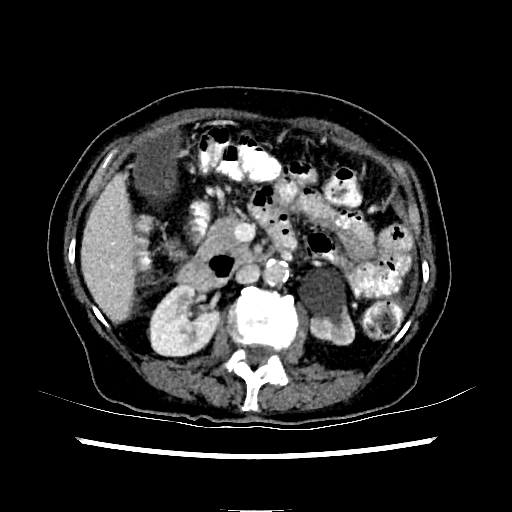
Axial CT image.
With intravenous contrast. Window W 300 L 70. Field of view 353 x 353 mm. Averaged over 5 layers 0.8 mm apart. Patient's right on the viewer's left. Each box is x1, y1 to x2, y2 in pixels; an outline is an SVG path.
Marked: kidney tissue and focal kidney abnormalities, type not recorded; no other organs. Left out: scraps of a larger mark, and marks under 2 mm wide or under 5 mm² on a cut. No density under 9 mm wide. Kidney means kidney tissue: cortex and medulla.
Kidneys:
Right kidney x1=148 y1=283 x2=220 y2=357, at the level of its mid portion. Left kidney tissue: x1=308 y1=304 x2=357 y2=346; the slice crosses its mid portion.
No focal abnormality is marked in either kidney on this image.